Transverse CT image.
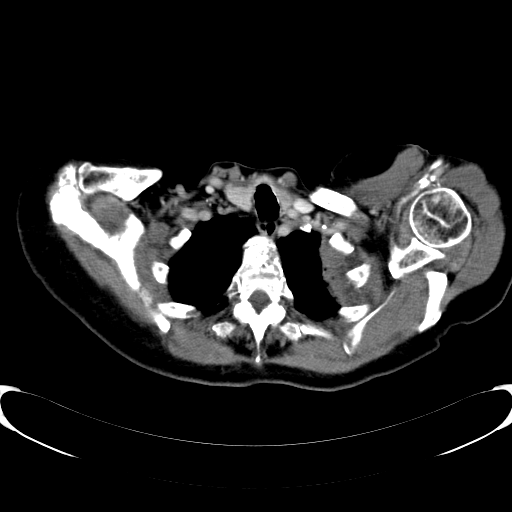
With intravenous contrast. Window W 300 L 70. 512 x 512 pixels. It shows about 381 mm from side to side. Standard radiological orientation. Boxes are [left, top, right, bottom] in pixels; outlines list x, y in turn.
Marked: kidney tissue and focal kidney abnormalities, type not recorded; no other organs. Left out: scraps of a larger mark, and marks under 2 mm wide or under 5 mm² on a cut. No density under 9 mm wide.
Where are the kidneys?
No kidney is on this slice, which lies roughly 19 cm above the level of the kidneys.
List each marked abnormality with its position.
None.